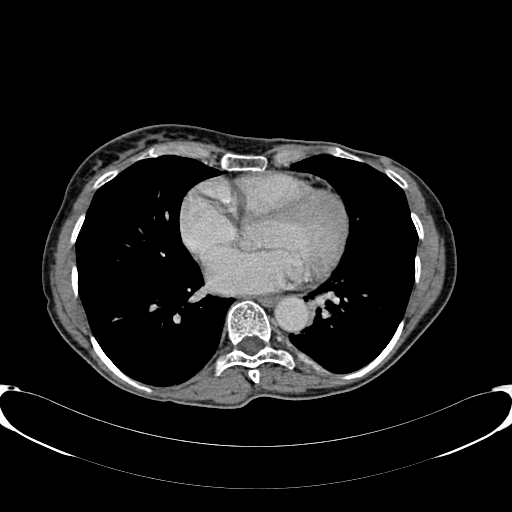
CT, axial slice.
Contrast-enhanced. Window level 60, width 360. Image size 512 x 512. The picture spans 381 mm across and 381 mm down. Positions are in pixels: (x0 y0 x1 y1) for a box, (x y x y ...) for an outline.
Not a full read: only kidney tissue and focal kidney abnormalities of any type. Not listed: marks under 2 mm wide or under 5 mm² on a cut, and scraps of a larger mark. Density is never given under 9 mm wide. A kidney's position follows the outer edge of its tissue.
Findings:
This slice is about 9 cm above the level of the kidneys and shows no kidney.